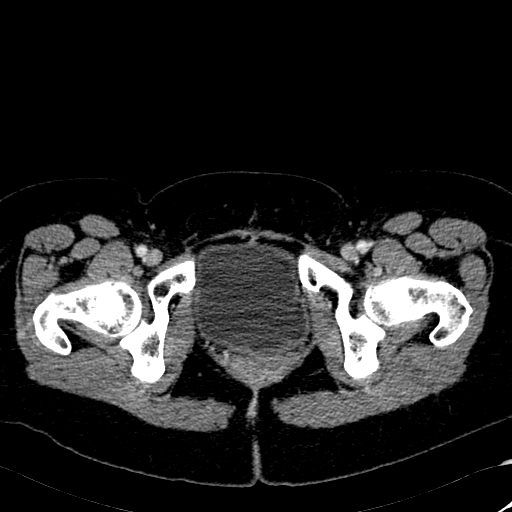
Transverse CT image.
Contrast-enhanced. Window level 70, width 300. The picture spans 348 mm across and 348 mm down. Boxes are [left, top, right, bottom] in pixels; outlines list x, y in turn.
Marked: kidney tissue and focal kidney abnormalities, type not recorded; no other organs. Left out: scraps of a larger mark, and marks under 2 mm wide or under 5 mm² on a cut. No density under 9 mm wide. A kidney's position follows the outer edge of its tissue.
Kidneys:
This slice is about 15 cm below the level of the kidneys and shows no kidney.